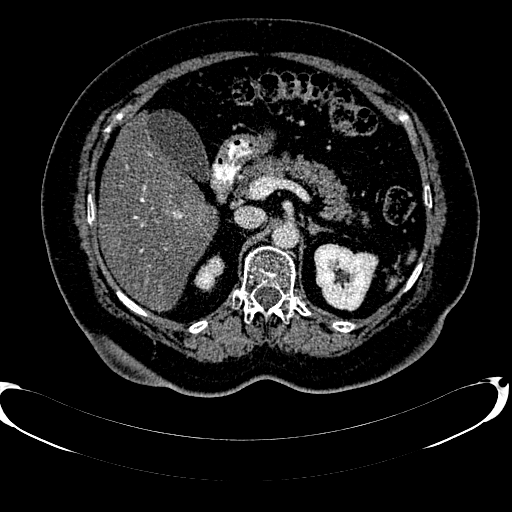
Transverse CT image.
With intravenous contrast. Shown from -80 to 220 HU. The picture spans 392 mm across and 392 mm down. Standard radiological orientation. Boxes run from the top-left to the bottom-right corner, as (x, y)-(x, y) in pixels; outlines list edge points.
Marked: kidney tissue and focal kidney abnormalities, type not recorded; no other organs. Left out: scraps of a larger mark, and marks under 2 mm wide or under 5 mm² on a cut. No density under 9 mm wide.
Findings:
The right renal parenchyma is at (195, 255)-(225, 291), cut through its upper third. The left renal parenchyma is at (312, 242)-(378, 312).
No lesion is recorded in either kidney on this cut.